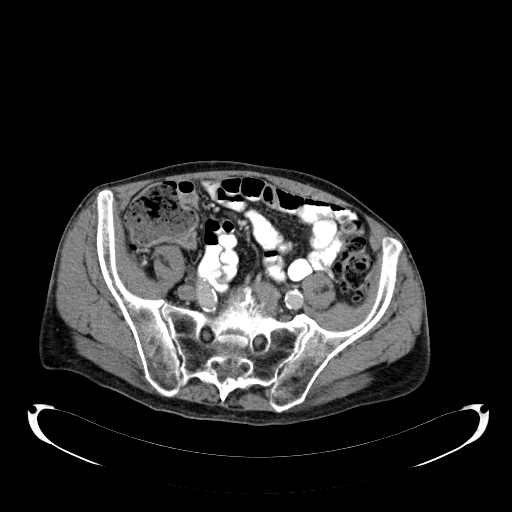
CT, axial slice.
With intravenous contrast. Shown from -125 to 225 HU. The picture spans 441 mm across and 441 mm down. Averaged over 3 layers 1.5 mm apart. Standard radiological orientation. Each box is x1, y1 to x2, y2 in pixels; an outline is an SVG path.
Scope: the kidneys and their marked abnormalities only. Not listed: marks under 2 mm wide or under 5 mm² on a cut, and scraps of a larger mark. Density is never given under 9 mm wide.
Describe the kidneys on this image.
No kidney is on this slice, which lies about 4 cm below the level of the kidneys.